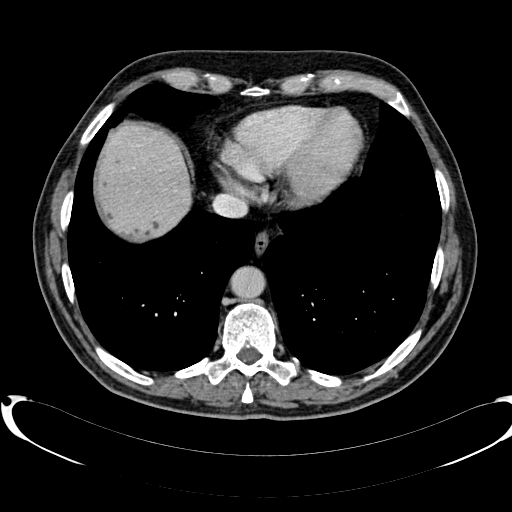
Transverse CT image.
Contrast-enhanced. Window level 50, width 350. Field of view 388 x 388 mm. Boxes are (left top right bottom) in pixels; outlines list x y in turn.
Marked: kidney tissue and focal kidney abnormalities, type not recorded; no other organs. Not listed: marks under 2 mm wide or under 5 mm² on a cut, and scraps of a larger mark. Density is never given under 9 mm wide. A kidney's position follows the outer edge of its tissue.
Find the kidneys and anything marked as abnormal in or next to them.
The slice lies above the level of the kidneys, by about 9 cm; no kidney tissue is cut.